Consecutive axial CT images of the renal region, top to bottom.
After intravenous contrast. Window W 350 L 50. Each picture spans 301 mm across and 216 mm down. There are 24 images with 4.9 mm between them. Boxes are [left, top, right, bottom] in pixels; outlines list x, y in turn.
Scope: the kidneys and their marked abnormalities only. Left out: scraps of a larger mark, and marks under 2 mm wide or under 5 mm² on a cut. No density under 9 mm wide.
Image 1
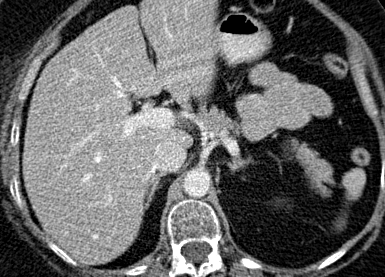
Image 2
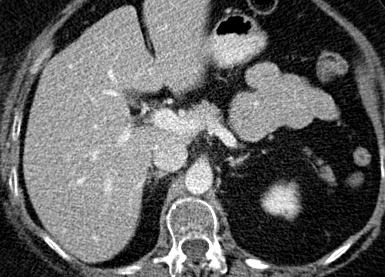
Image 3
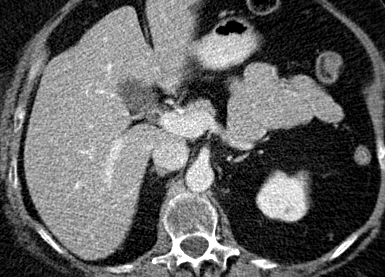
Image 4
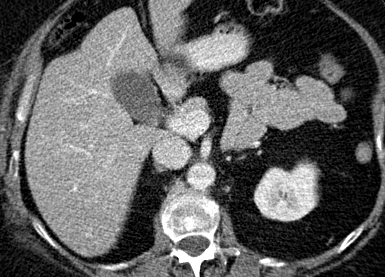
The left kidney comes into view on image 2. On image 2, left kidney [261, 185, 300, 219].
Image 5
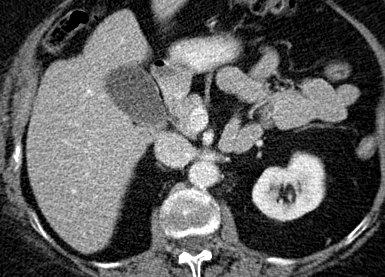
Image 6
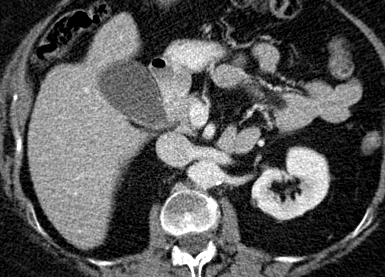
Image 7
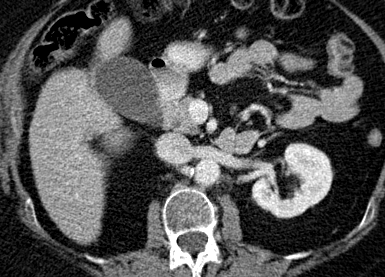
On image 7, left kidney [250, 142, 335, 220]. Lesion of the left kidney, medial upper pole, 7 by 5 mm, on image 6 at [250, 196, 260, 207].
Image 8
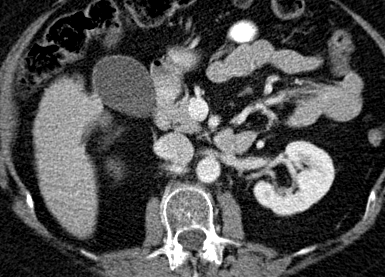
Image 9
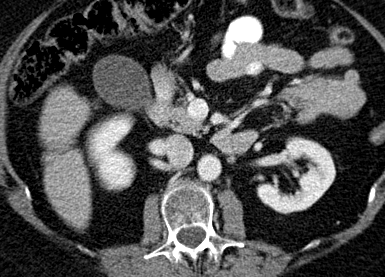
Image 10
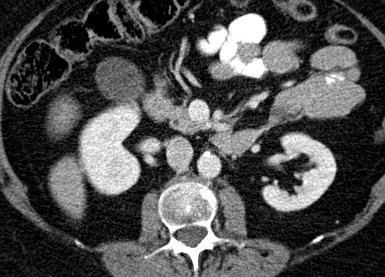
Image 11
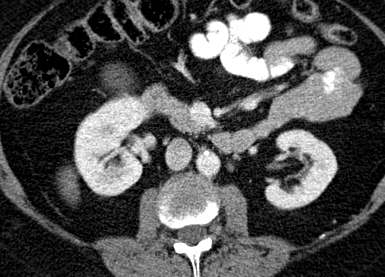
The right kidney comes into view on image 9. Image 10: right kidney [79, 104, 142, 196] and left kidney [260, 131, 338, 213]. No lesion is marked on images 8 to 11.
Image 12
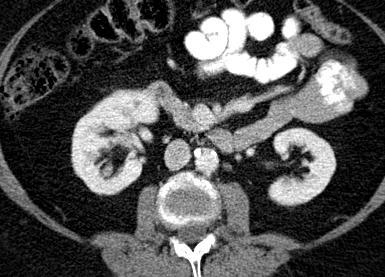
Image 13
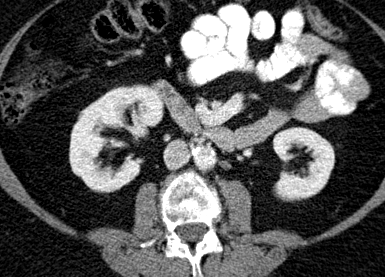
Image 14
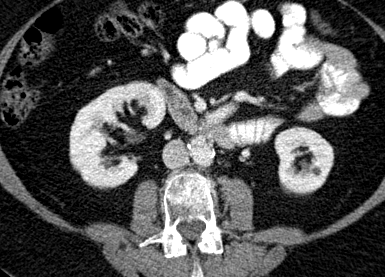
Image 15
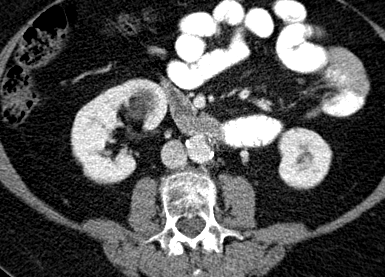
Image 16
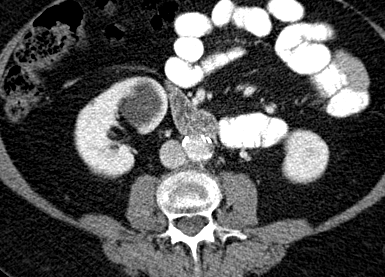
Image 13: right kidney [67, 85, 165, 194] and left kidney [271, 126, 337, 202]. 8 by 7 mm lesion of the left kidney, posterolateral lower pole, on image 14 at [312, 166, 322, 177]. The right kidney has a lesion of 6 by 4 mm, on image 16 at [89, 99, 95, 107]. Another lesion on the right continues beyond image 16.
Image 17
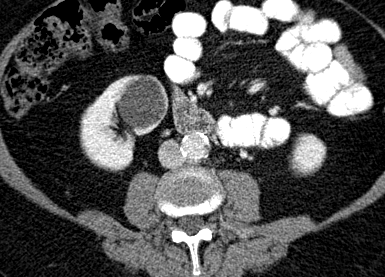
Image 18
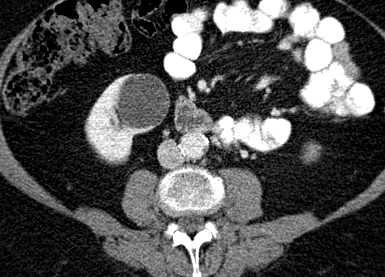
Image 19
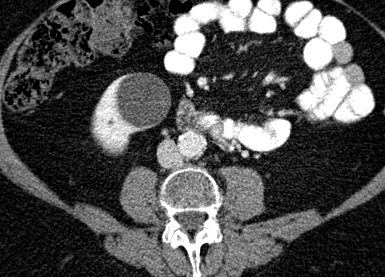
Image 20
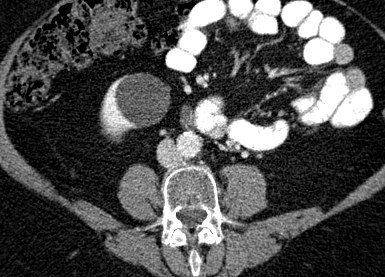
On image 20, right kidney outline [122, 78, 123, 79, 116, 89, 116, 103, 123, 116, 135, 126, 129, 128, 120, 137, 113, 137, 106, 132, 103, 125, 103, 107, 105, 96, 109, 88, 113, 83]. The left kidney has a lesion of 6 by 5 mm, medial lower pole, on image 17 at [287, 152, 296, 162]. A lesion on the right continues beyond image 20. Left kidney: last seen on image 18.
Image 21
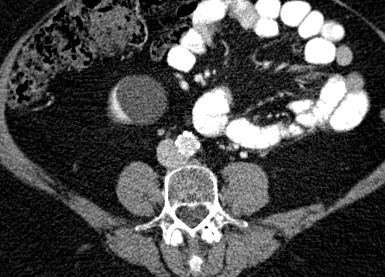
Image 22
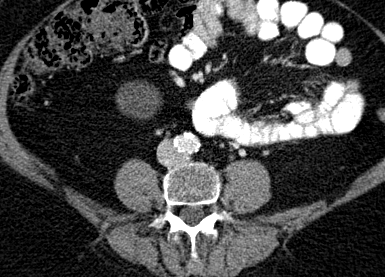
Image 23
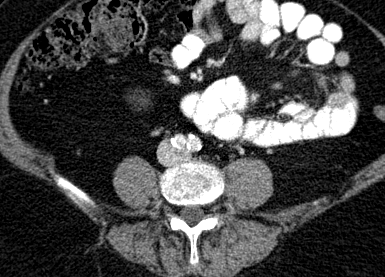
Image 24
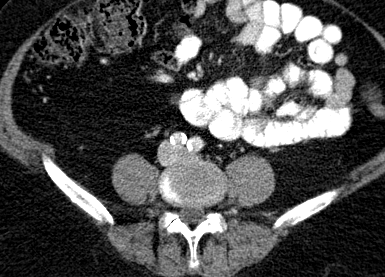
44 by 42 mm lesion of the right kidney, on images 15 to 23, widest on image 19 at outline [134, 74, 146, 74, 161, 79, 165, 83, 170, 92, 170, 107, 168, 112, 159, 122, 152, 126, 132, 126, 124, 121, 117, 109, 116, 89, 126, 77]; about 10 HU inside, close to water in density, lower than the kidney tissue beside it (about 170 HU). The right kidney ends on image 21.
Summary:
Right kidney: about 120 mL of kidney tissue, two marked lesions.
The left kidney measures about 10 cm from pole to pole (tissue volume about 120 mL), with three marked lesions seen on these images.